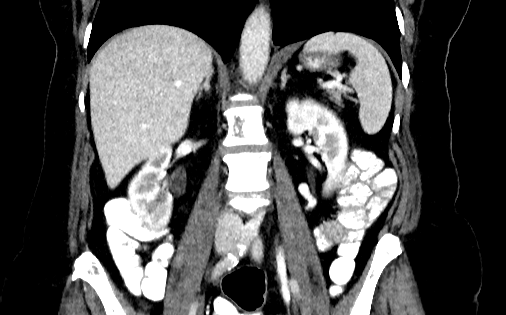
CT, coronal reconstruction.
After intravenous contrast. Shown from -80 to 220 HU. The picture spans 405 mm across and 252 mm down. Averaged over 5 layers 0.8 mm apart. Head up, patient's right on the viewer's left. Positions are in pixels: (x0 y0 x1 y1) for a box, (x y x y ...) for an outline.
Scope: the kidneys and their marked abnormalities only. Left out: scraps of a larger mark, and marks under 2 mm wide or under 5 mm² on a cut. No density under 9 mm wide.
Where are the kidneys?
Right kidney (126 146 174 233). The left renal parenchyma is at (285 97 350 194).
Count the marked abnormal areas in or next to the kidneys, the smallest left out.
None.
No lesion is recorded in either kidney on this cut.